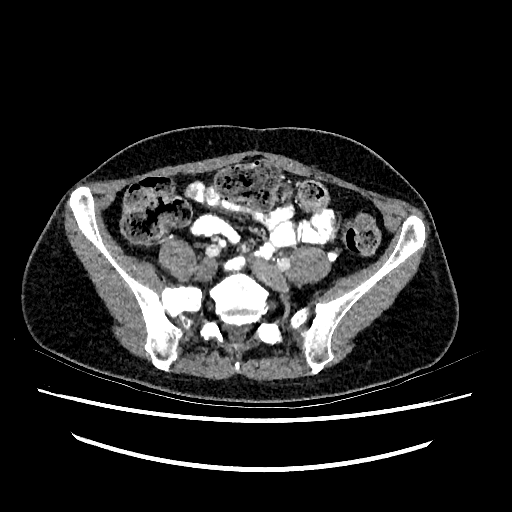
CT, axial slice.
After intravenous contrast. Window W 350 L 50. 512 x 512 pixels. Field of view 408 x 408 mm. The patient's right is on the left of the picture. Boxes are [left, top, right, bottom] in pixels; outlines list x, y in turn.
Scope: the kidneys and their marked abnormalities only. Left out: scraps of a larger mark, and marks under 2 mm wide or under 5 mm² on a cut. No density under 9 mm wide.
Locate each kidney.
No kidney is on this slice, which lies about 7 cm below the level of the kidneys.
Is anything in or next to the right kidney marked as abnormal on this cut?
No.
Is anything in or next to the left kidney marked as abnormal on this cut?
No.